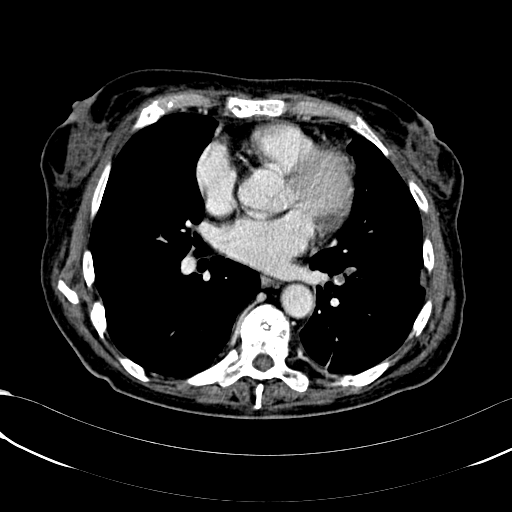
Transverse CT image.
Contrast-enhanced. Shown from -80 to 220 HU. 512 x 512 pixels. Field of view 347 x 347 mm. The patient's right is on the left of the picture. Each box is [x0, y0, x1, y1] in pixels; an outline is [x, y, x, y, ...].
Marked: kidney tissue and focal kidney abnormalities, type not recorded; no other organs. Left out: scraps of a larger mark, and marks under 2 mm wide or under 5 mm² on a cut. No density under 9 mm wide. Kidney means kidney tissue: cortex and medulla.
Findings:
This slice is roughly 8 cm above the level of the kidneys and shows no kidney.